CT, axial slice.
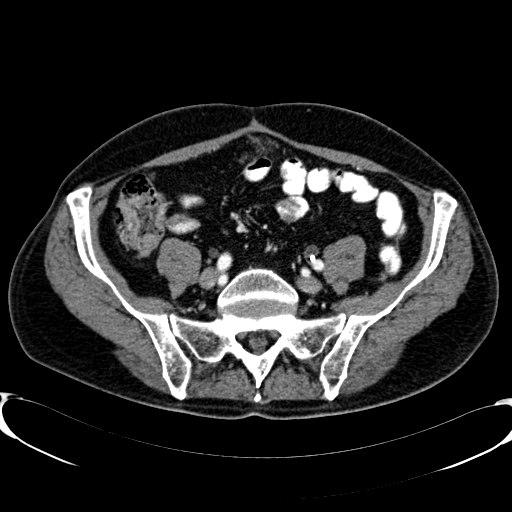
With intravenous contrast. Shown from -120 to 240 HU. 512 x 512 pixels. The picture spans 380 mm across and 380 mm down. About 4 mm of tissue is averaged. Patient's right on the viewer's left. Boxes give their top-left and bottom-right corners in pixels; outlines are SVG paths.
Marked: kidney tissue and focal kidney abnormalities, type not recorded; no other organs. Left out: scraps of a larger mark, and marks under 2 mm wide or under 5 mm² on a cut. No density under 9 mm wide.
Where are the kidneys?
No kidney is on this slice, which lies roughly 9 cm below the level of the kidneys.
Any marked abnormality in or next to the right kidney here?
No.
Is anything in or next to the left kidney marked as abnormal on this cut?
No.